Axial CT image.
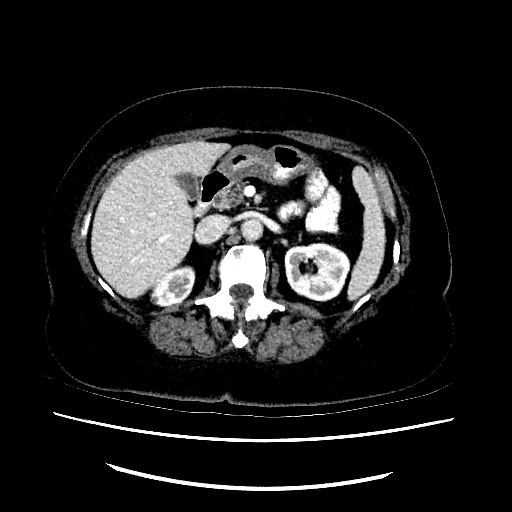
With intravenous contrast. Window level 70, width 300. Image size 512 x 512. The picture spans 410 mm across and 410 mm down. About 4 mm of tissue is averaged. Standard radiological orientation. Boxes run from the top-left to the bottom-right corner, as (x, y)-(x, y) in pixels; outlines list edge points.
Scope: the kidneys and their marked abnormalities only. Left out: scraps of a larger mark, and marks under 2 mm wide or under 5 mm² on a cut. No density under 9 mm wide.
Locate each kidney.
Right kidney tissue: outline (182, 268) (191, 268) (194, 271) (195, 275) (193, 289) (188, 297) (172, 306) (157, 305) (159, 298) (157, 296) (154, 297) (153, 292) (158, 282) (168, 273), cut through its upper pole. Left kidney tissue: outline (314, 244) (326, 244) (340, 250) (347, 256) (350, 264) (350, 269) (341, 292) (335, 297) (324, 301) (313, 300) (301, 296) (291, 287) (286, 276) (286, 252) (291, 247) (309, 246).
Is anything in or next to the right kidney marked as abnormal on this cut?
Yes. 7 by 5 mm abnormality of the right kidney, posterolateral part, at (150, 295)-(160, 305).
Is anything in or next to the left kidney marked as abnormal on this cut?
No. The left kidney shows no marked abnormality here.